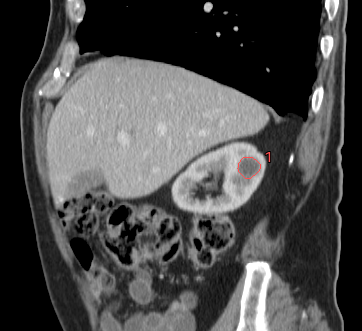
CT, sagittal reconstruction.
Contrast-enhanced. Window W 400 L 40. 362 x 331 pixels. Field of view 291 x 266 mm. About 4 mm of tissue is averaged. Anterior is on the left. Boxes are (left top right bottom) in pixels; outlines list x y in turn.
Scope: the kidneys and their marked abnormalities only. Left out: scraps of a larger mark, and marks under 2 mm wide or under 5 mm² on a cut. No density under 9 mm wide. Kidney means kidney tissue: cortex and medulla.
Right kidney (170 140 268 215).
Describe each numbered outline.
1. Focal abnormality of the right kidney, posterior part, 16 by 15 mm, average density 20 HU, near water density.